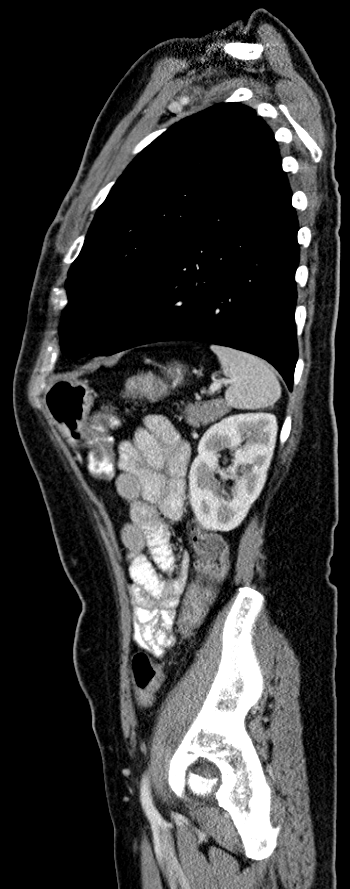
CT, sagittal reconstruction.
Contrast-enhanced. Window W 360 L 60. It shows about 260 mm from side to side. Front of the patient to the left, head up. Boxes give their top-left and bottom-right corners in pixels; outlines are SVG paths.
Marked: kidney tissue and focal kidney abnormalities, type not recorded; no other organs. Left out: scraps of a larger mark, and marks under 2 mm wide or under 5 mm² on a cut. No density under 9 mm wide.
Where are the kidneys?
Left kidney tissue: outline M258 413H266L271 416H274L277 421V438L275 441L274 451L267 468L265 483L243 519L234 529L226 531L208 530L204 528L197 519L192 508L190 494V471L191 466L199 454L198 445L205 434L212 427L221 421L238 415Z.
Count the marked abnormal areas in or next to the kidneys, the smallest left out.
None.
No focal abnormality is recorded in the left kidney on this cut.